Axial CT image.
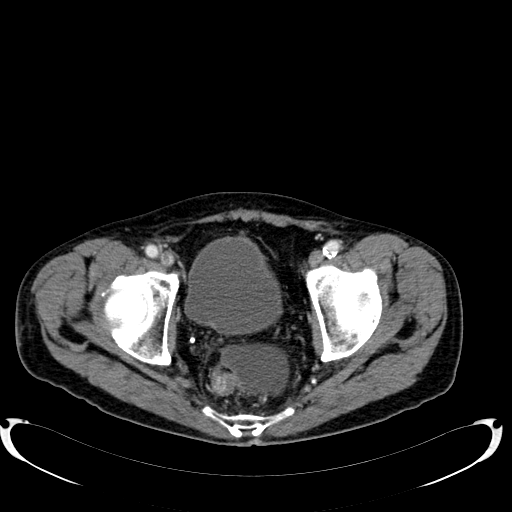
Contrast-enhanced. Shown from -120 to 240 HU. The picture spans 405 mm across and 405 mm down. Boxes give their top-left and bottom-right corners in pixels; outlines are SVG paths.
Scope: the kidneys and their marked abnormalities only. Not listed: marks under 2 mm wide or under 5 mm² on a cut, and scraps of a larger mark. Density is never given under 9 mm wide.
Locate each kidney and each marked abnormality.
The slice lies below the level of the kidney, by about 13 cm; no kidney tissue is cut.